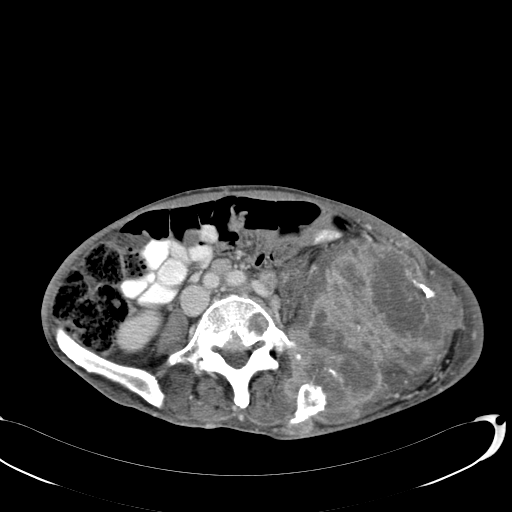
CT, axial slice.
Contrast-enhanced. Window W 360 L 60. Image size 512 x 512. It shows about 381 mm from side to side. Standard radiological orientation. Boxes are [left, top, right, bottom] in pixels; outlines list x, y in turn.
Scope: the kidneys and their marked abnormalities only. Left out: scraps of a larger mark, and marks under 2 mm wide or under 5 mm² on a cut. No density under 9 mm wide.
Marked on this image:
The right renal parenchyma is at [116, 311, 161, 352]; the slice crosses its lower pole. The left kidney is not seen on this cut.
The right kidney shows no marked lesion here.